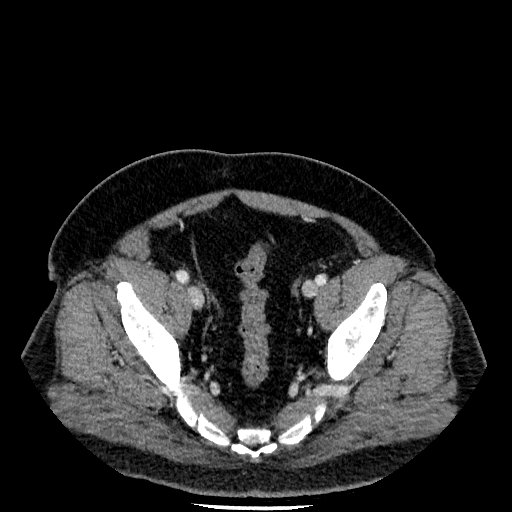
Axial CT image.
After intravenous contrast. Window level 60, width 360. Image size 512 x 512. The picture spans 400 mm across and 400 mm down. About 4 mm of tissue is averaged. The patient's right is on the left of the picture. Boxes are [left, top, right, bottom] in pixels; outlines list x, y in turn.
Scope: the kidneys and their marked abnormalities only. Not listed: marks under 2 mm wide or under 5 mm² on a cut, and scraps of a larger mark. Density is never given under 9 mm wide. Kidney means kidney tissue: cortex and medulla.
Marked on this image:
No kidney is on this slice, which lies roughly 11 cm below the level of the kidney.